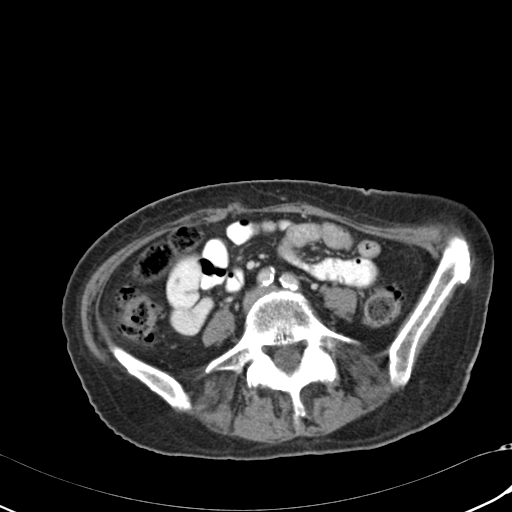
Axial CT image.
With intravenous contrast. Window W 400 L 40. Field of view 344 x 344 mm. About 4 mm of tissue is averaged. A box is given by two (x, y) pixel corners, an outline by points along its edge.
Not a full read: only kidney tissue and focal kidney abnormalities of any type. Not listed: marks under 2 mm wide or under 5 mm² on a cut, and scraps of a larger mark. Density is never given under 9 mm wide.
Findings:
The slice lies below the level of the kidneys, by about 3 cm; no kidney tissue is cut.